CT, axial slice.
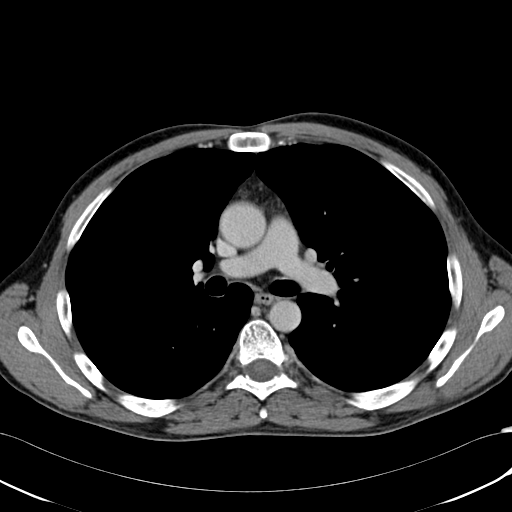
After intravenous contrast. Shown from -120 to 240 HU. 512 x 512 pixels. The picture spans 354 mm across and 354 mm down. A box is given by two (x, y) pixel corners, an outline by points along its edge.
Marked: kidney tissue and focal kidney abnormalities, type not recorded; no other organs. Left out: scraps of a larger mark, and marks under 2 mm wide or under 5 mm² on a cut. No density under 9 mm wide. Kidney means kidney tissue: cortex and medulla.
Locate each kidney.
This slice is about 18 cm above the level of the kidneys and shows no kidney.
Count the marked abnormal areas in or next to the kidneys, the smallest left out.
None.